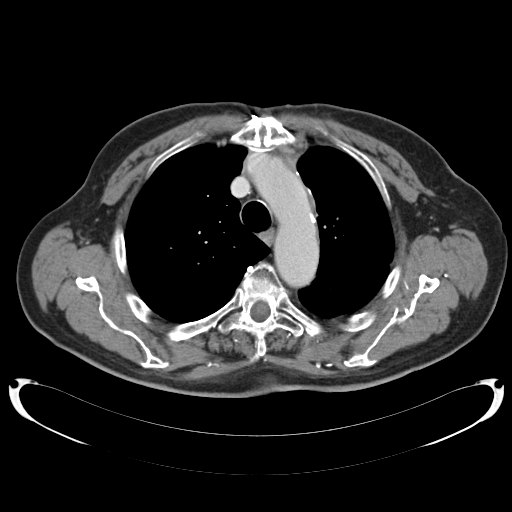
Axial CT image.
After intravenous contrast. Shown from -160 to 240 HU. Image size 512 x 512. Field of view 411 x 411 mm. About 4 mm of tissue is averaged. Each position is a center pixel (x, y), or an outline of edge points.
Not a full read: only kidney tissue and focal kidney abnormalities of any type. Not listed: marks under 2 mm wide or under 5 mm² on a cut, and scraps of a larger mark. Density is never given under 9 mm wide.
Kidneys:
The slice lies above the level of the kidneys, by about 21 cm; no kidney tissue is cut.